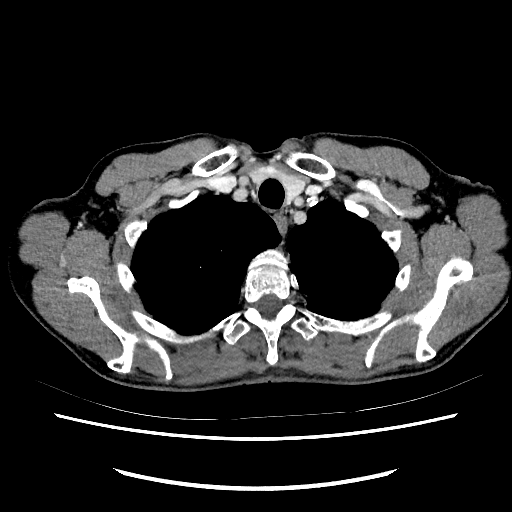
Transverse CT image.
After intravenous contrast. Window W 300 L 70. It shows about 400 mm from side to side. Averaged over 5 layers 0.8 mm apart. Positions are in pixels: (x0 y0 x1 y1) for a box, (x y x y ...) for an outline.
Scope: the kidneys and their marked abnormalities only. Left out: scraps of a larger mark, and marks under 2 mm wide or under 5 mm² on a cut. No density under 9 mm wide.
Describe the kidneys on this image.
The slice lies above the level of the kidneys, by about 24 cm; no kidney tissue is cut.